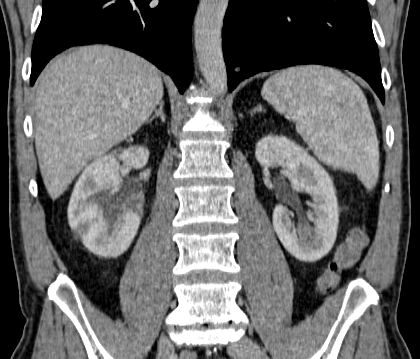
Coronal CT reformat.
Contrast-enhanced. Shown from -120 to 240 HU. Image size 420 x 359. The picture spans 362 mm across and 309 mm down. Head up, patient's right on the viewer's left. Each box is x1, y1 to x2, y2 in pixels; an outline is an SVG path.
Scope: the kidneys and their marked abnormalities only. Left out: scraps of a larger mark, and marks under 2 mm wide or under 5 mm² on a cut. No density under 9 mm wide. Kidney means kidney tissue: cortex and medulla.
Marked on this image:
Right kidney tissue: outline M134 146H142L147 150V162L145 167L142 169H135L121 160L119 168L121 186L116 198L105 200L101 202L100 204L104 213L110 219H113L117 215L121 205L126 199L129 198L135 192H143L144 204L142 207L140 223L136 237L132 241L130 247L119 258H100L91 253L84 243L75 236L71 229L69 217L70 199L73 188L80 177L82 171L86 168L88 164H90L103 155L119 152L122 150H127Z. Left kidney tissue: outline M265 136H284L290 139L298 146L303 148L314 160L320 164L332 179L335 194L337 195L339 205V225L337 238L331 251L326 256L315 263H303L301 261H298L283 246L274 230L273 212L275 207L278 205L284 206L294 213V216L292 217V221L296 226H303L304 223H308L310 226H312L315 222L313 219L309 216L312 210L308 205V202H310L312 199L311 197L305 192H303L300 186L291 184L288 178V167L285 164L275 165L273 167L267 168L262 167L257 160L255 150L257 148L259 141Z.
Right renal lesion, at x1=80 y1=223 x2=90 y2=233; only its edge is cut here.
The left kidney shows no marked lesion here.